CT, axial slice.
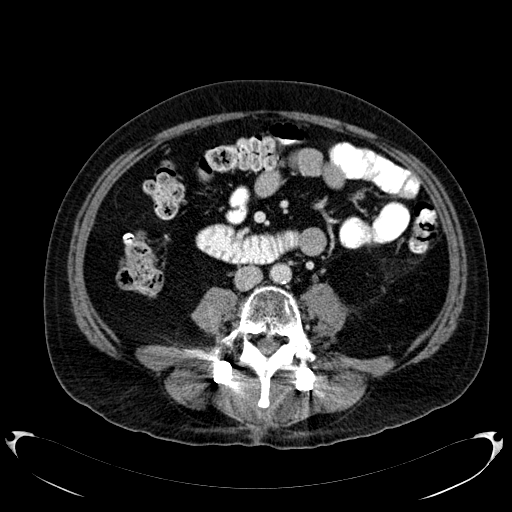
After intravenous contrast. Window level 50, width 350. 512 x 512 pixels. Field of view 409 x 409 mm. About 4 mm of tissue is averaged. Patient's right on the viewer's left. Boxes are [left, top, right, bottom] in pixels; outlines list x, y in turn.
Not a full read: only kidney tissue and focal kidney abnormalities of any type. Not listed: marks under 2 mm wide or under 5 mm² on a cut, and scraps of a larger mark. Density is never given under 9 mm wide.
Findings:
The slice lies below the level of the kidneys, by less than 3 cm; no kidney tissue is cut.